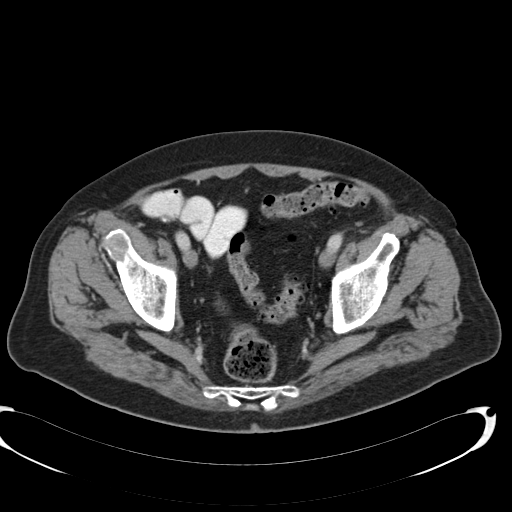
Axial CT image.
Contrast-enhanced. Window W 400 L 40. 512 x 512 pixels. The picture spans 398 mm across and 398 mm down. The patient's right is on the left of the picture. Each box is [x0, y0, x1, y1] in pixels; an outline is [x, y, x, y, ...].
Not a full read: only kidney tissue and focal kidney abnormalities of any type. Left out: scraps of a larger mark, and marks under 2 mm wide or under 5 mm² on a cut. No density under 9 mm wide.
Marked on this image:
No kidney is on this slice, which lies about 15 cm below the level of the kidneys.